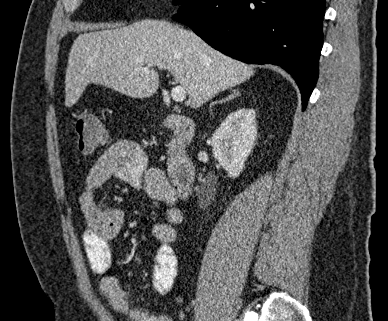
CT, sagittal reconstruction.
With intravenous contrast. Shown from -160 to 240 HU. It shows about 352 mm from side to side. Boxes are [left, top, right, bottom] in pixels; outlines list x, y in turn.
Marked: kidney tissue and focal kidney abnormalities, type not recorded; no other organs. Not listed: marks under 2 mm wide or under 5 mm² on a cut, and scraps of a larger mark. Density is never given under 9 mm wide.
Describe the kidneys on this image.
Right kidney tissue: outline [243, 108, 250, 108, 257, 112, 254, 119, 256, 121, 259, 136, 254, 149, 246, 161, 243, 170, 238, 176, 230, 179, 227, 176, 228, 172, 222, 167, 215, 157, 215, 154, 211, 147, 211, 138, 228, 115].
The right kidney shows no marked focal lesion here.